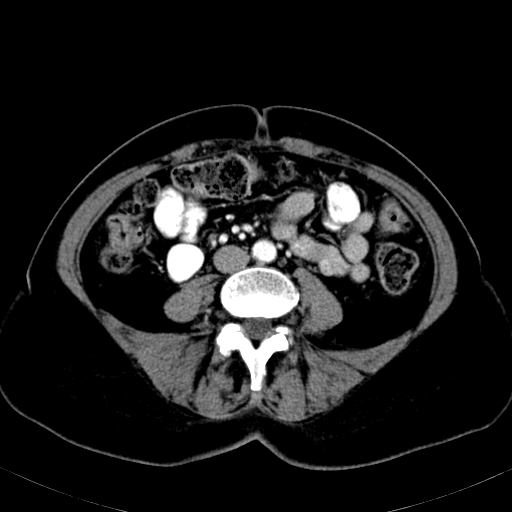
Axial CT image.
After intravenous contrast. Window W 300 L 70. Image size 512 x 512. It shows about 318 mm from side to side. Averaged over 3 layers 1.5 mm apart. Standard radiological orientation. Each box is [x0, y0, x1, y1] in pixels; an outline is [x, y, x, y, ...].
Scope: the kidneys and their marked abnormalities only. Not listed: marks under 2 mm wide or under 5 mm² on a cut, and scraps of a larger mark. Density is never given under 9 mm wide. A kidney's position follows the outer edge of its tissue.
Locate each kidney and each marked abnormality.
This slice is roughly 3 cm below the level of the kidneys and shows no kidney.